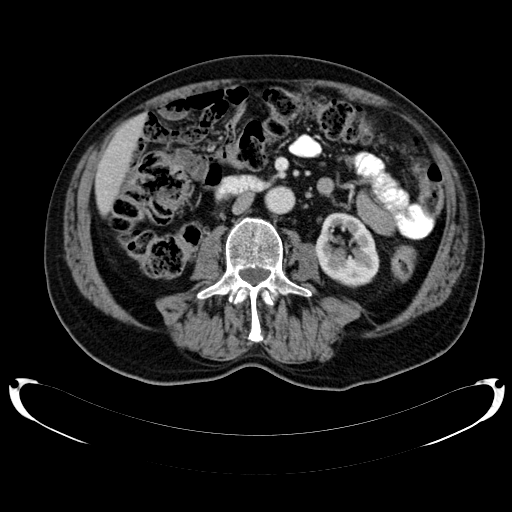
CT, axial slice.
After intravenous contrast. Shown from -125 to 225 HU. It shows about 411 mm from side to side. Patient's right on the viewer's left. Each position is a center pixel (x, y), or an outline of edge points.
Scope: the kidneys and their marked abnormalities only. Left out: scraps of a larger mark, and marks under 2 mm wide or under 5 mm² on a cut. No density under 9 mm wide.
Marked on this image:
The right kidney ends at about this level. Left kidney tissue: outline (332, 213) (347, 213) (358, 218) (362, 221) (369, 232) (372, 234) (378, 252) (379, 271) (373, 279) (367, 284) (361, 286) (342, 284) (330, 278) (324, 272) (318, 262) (316, 255) (316, 241) (318, 240) (321, 233) (323, 222) (327, 216).
No focal abnormality is recorded in the left kidney on this cut.